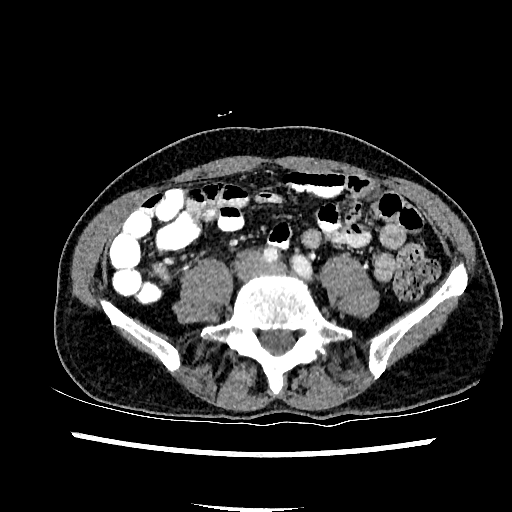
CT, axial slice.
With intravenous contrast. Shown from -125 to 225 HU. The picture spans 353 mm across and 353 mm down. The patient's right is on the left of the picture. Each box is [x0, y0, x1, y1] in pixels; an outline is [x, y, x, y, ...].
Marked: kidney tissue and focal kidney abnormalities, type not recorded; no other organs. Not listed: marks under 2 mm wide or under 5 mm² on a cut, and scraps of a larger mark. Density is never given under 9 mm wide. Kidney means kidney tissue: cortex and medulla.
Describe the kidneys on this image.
The slice lies below the level of the kidneys, by about 5 cm; no kidney tissue is cut.